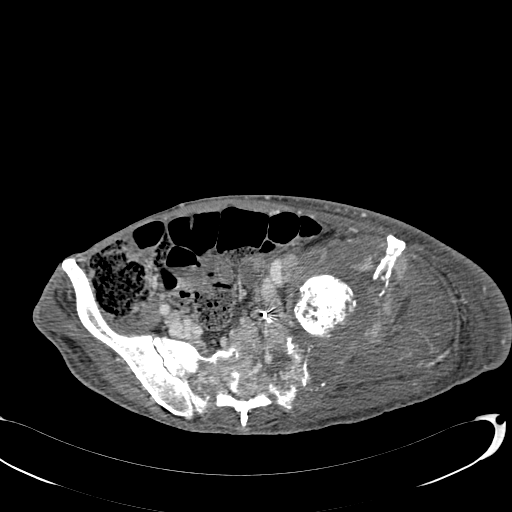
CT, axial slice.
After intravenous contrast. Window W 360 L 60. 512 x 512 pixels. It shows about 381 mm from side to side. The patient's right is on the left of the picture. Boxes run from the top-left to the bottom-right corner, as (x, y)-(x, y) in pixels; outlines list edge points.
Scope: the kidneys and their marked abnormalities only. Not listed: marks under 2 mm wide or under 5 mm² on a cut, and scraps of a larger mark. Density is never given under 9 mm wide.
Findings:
This slice is about 5 cm below the level of the kidney and shows no kidney.